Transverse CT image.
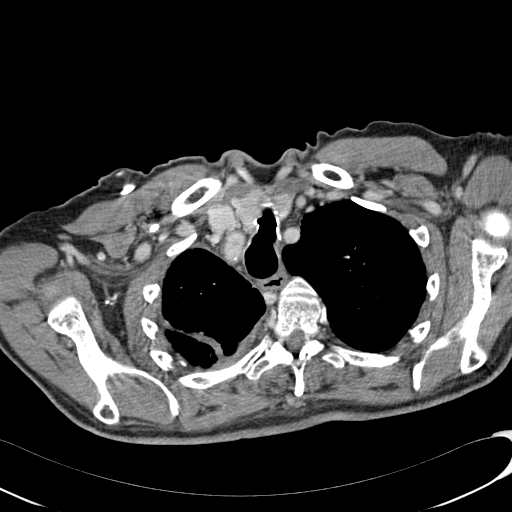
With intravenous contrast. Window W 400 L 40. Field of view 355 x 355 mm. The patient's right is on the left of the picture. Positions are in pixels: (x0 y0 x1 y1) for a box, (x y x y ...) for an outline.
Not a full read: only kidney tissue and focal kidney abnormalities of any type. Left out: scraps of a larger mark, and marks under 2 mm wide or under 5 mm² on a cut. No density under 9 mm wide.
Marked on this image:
The slice lies above the level of the kidneys, by roughly 22 cm; no kidney tissue is cut.